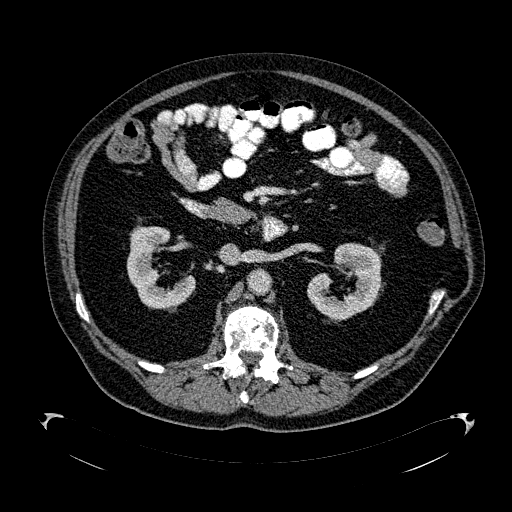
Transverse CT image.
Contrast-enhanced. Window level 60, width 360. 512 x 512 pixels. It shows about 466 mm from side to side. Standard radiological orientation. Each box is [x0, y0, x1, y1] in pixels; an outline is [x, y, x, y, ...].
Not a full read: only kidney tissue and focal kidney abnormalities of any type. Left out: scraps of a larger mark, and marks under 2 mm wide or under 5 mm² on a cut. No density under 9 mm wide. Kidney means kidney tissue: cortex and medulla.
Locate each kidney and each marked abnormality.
Right kidney [125, 225, 198, 312]. The left renal parenchyma is at [305, 241, 383, 321].
The right kidney has a focal lesion of 10 x 9 mm, posterior part, at [165, 303, 179, 315].
No focal lesion is recorded in the left kidney on this cut.